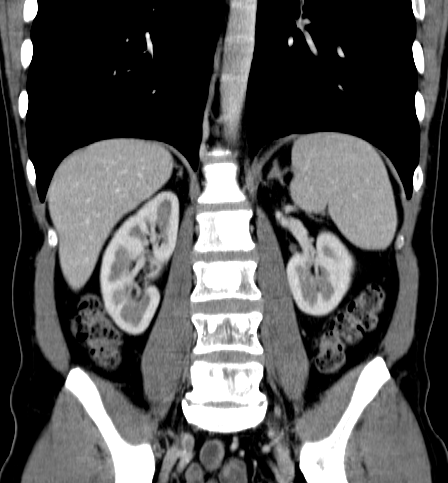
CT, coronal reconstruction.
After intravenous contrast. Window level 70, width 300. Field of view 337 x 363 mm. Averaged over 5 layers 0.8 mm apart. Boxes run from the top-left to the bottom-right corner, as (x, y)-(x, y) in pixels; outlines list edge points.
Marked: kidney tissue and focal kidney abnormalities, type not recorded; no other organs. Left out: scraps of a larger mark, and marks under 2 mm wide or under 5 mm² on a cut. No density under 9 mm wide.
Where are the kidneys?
The right renal parenchyma is at (98, 189)-(181, 337). Left kidney tissue: (285, 231)-(356, 318).
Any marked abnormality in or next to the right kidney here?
No. The right kidney shows no marked focal lesion here.
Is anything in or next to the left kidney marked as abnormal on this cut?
No. No focal lesion is recorded in the left kidney on this cut.